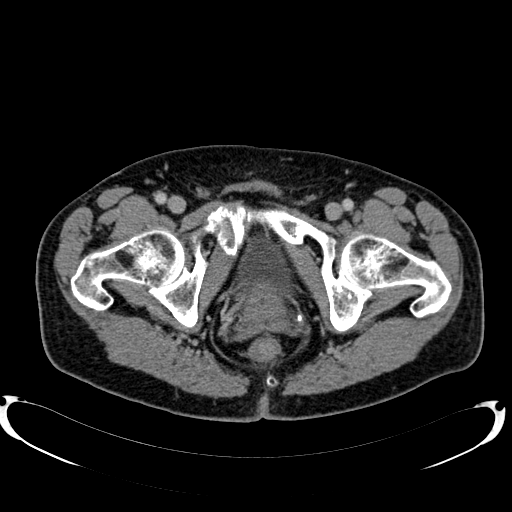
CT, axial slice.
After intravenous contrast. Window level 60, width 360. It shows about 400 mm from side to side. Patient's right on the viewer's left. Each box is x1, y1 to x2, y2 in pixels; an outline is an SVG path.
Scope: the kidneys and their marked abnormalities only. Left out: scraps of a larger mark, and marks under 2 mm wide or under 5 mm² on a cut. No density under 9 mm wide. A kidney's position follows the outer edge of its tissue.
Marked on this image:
The slice lies below the level of the kidneys, by about 18 cm; no kidney tissue is cut.